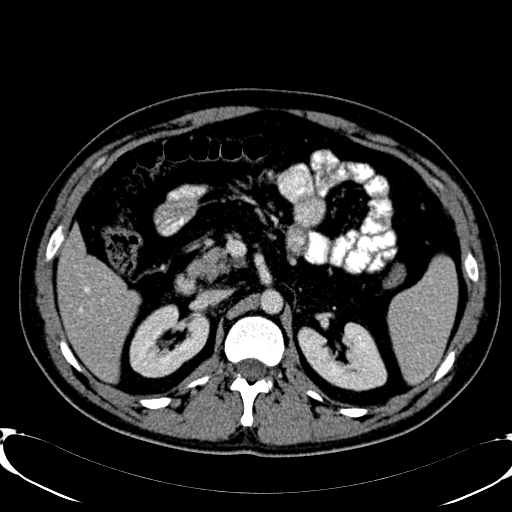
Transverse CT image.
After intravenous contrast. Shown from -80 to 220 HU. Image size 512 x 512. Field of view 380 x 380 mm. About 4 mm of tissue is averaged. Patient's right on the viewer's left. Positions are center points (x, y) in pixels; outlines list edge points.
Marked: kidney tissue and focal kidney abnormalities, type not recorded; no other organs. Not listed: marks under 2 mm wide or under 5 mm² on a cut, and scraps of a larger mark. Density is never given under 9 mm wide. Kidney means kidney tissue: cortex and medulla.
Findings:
Right kidney tissue: outline (168, 306) (173, 306) (177, 309) (178, 319) (176, 324) (165, 333) (157, 342) (156, 348) (159, 351) (167, 350) (170, 352) (182, 343) (191, 334) (190, 324) (192, 320) (196, 317) (205, 318) (208, 320) (208, 338) (201, 349) (196, 354) (169, 375) (165, 375) (164, 377) (160, 378) (148, 378) (139, 373) (134, 368) (131, 362) (131, 342) (140, 325) (149, 316) (158, 310), cut through its mid portion. Left kidney tissue: outline (352, 323) (364, 328) (372, 338) (376, 346) (380, 358) (384, 364) (387, 378) (385, 383) (380, 387) (362, 390) (353, 390) (338, 387) (324, 379) (314, 369) (307, 360) (302, 350) (299, 341) (299, 333) (303, 329) (311, 329) (319, 333) (323, 337) (326, 348) (329, 350) (331, 356) (336, 361) (346, 365) (347, 365) (350, 362) (353, 362) (355, 360) (349, 356) (349, 347) (345, 343) (345, 328) (348, 324); the slice crosses its mid portion.
No focal abnormality is recorded in either kidney on this cut.